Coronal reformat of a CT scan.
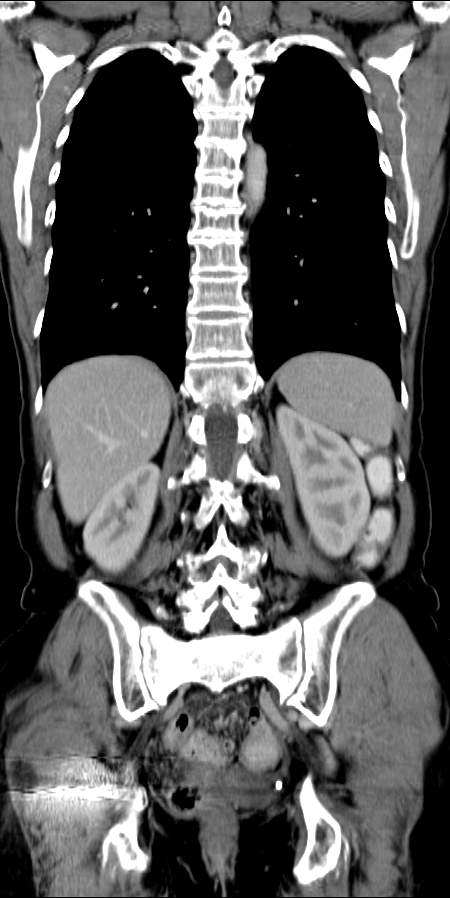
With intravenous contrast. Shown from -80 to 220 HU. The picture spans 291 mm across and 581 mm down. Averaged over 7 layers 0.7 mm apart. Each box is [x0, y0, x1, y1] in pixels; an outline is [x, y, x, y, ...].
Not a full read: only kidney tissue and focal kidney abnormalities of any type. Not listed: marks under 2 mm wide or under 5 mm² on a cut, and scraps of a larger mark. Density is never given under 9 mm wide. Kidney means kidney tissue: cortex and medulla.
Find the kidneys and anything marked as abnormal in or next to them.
Right kidney tissue: [81, 460, 162, 573]. Left kidney [275, 404, 372, 560].
No focal abnormality is recorded in either kidney on this cut.